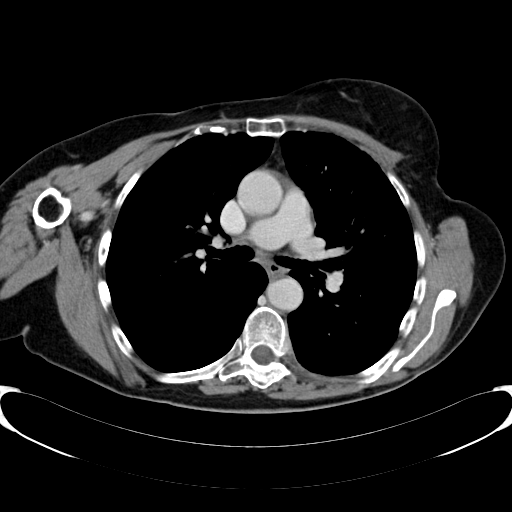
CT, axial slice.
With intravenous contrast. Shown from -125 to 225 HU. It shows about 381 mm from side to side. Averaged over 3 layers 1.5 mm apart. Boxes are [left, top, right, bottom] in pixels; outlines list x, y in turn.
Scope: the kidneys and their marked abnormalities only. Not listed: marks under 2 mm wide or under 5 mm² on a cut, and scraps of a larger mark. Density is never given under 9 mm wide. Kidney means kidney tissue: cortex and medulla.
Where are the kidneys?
The slice lies above the level of the kidneys, by about 11 cm; no kidney tissue is cut.
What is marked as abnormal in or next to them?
None.